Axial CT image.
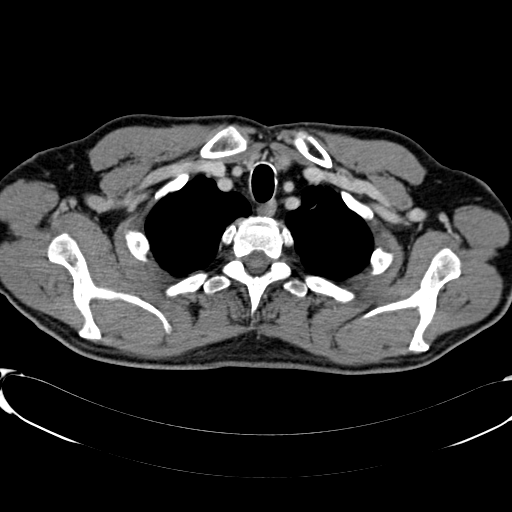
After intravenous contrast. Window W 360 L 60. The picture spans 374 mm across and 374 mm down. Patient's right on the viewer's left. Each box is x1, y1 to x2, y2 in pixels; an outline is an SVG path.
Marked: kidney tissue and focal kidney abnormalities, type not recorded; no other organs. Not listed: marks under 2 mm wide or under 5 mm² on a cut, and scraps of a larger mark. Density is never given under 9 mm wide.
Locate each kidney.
The slice lies above the level of the kidneys, by roughly 24 cm; no kidney tissue is cut.
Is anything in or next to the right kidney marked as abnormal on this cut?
No.
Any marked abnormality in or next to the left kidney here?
No.